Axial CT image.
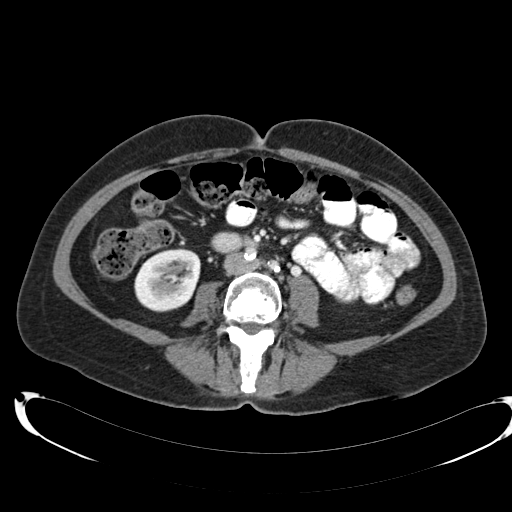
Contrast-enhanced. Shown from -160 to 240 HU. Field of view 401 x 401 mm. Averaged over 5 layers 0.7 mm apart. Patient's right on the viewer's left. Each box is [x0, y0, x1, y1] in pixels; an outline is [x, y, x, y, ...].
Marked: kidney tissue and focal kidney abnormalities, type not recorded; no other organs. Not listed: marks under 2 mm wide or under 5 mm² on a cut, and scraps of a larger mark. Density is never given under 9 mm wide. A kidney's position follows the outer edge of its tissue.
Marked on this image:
Right kidney tissue: [133, 247, 201, 312]; the slice crosses its lower pole. No left kidney on this image.
No focal abnormality is marked in the right kidney on this image.